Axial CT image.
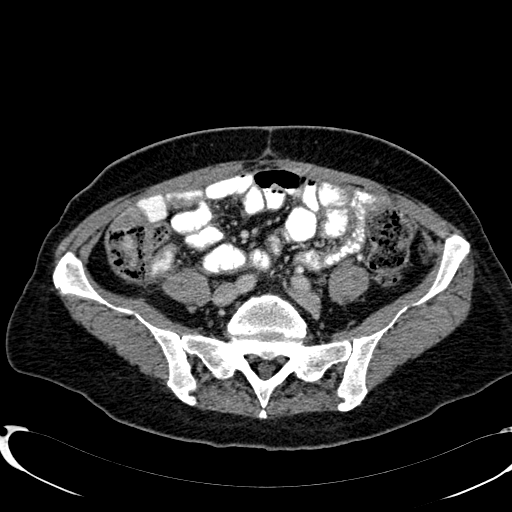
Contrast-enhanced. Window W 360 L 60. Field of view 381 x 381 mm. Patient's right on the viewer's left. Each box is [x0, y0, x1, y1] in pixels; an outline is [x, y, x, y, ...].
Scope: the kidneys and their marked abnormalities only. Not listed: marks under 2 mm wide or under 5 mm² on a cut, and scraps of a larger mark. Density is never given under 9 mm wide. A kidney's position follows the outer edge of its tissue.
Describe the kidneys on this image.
No kidney is on this slice, which lies roughly 5 cm below the level of the kidneys.